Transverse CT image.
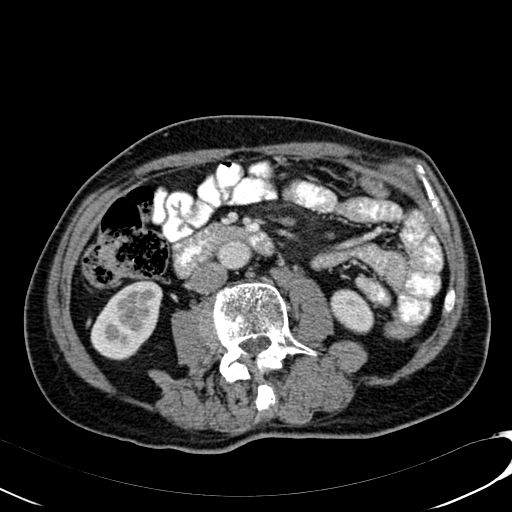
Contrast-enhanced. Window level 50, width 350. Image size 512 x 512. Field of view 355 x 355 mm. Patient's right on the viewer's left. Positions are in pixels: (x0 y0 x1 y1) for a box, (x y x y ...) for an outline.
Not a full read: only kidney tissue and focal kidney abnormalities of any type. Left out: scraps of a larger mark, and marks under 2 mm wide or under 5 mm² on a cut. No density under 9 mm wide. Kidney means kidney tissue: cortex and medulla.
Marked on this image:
The right renal parenchyma is at (89 280 164 360), cut through its lower third. Left kidney (330 289 375 333), at the level of its lower third.
No lesion is recorded in either kidney on this cut.